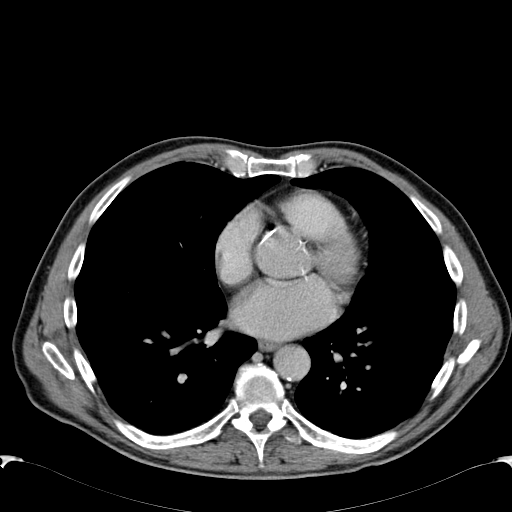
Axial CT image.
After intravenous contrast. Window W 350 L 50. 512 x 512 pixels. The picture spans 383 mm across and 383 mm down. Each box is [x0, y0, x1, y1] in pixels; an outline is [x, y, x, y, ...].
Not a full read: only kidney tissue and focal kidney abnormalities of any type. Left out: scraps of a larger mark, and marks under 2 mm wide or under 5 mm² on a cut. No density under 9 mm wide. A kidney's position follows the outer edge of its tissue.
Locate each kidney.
The slice lies above the level of the kidneys, by roughly 9 cm; no kidney tissue is cut.
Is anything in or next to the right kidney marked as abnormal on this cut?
No.
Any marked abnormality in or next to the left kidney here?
No.